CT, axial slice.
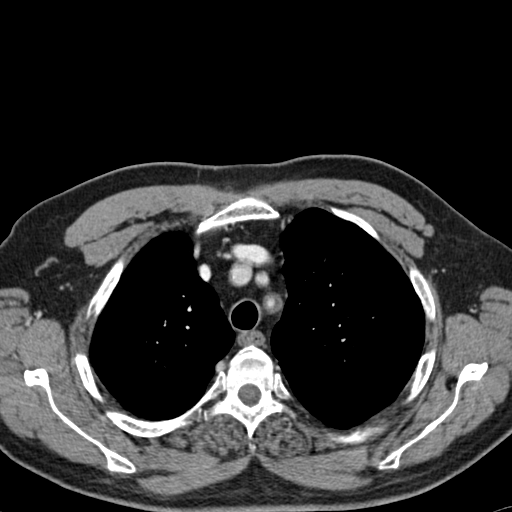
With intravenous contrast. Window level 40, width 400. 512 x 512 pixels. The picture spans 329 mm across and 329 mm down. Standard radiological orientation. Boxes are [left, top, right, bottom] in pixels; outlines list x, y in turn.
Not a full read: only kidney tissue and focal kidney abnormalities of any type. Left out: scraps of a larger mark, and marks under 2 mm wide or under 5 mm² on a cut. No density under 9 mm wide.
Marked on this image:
This slice is about 18 cm above the level of the kidneys and shows no kidney.